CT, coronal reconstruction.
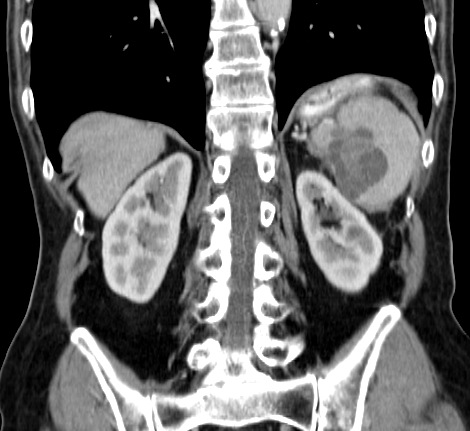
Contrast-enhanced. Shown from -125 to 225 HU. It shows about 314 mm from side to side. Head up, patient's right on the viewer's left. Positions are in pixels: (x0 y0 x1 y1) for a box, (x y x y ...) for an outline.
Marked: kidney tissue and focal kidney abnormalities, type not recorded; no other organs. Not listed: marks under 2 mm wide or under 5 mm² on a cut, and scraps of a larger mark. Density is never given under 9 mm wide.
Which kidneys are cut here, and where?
The right renal parenchyma is at (100 151 194 305). The left renal parenchyma is at (294 167 385 293).
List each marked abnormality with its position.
Lesion of the left kidney, at (346 224 363 238); only its edge is cut here.